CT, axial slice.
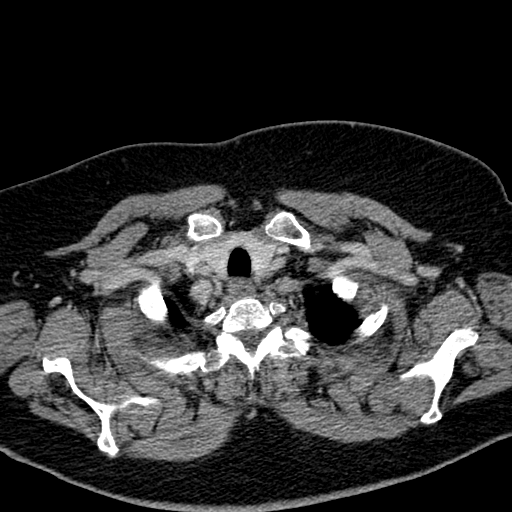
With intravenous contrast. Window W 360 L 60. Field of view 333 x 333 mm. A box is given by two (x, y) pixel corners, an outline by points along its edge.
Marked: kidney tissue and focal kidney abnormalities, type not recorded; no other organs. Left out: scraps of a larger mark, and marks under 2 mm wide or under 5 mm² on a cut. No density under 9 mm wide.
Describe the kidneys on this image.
No kidney is on this slice, which lies roughly 23 cm above the level of the kidneys.